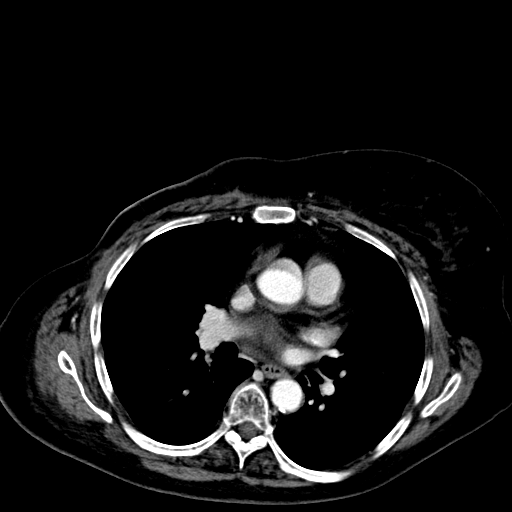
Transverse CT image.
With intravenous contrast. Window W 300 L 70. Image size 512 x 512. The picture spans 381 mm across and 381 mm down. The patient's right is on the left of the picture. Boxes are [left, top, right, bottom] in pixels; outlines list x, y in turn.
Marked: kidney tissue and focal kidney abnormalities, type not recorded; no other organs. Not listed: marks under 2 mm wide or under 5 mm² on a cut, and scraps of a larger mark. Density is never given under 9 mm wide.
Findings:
The slice lies above the level of the kidneys, by roughly 11 cm; no kidney tissue is cut.